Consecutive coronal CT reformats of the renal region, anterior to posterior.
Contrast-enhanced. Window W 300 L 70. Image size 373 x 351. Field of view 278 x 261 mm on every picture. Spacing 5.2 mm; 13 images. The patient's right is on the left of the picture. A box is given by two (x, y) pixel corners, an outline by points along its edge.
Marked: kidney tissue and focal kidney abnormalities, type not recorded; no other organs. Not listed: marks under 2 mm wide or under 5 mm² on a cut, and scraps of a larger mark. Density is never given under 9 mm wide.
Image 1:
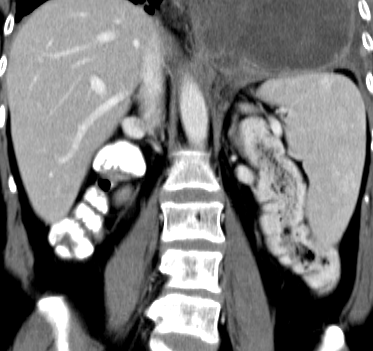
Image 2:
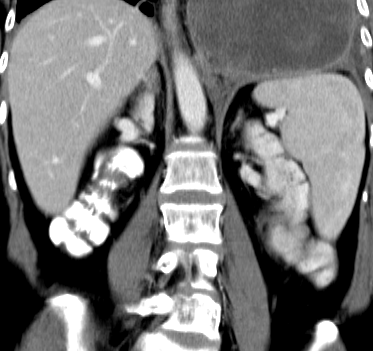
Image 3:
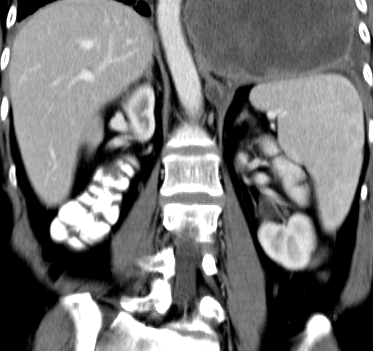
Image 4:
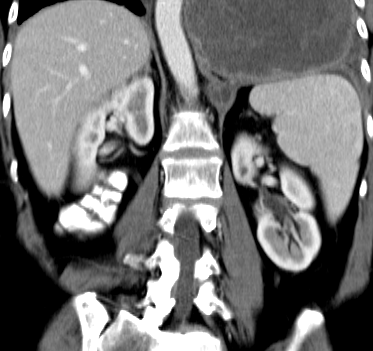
The left kidney comes into view on image 2. The right kidney comes into view on image 2. No focal abnormality is marked on images 1 to 4.
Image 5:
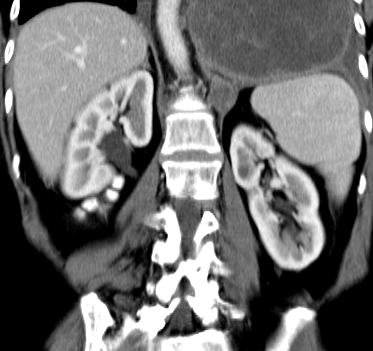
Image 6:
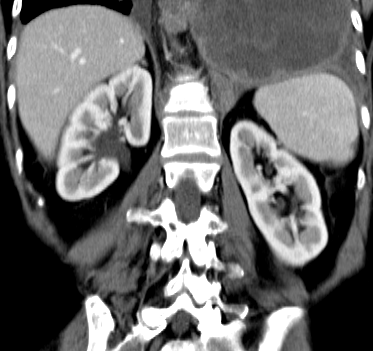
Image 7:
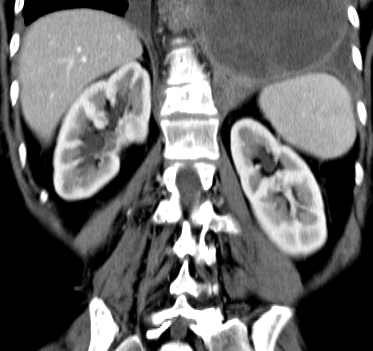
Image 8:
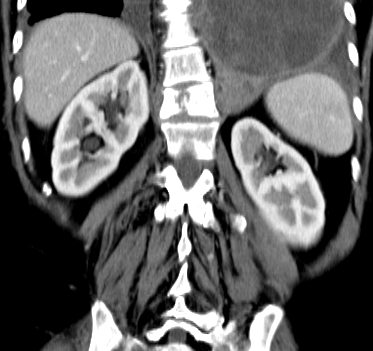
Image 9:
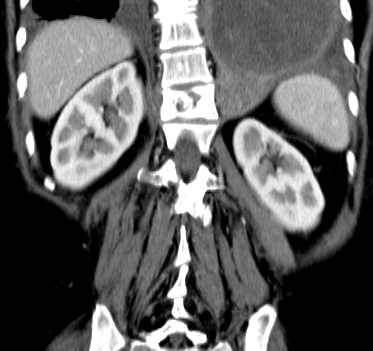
On image 9, right kidney (48, 59)-(146, 192) and left kidney (231, 116)-(326, 234). No focal abnormality is marked on images 5 to 9.
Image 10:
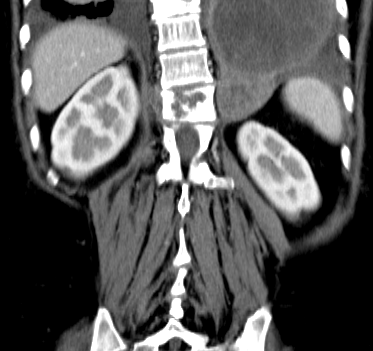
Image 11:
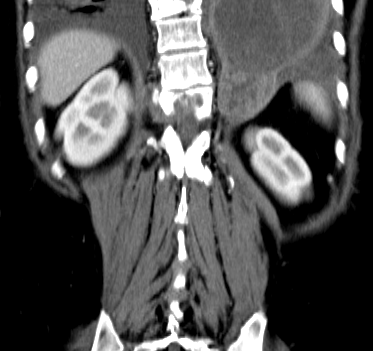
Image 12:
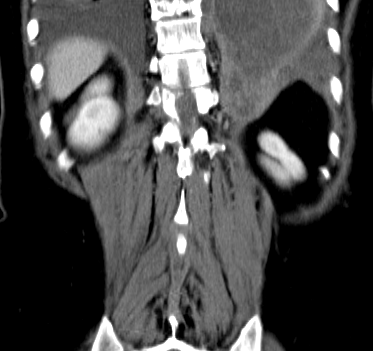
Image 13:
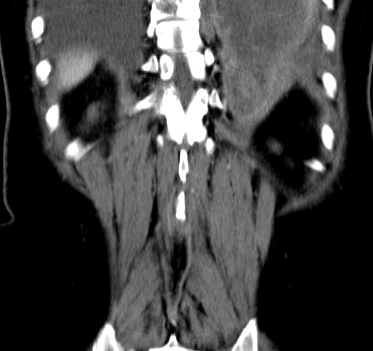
Images 10 to 13: no focal abnormality recorded. Left kidney: last seen on image 12. Right kidney: last seen on image 12.
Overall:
The right kidney measures about 11.5 cm from pole to pole (tissue volume about 150 mL), with no marked focal abnormalities.
Left kidney: about 12.5 cm long, about 140 mL of kidney tissue, no marked focal abnormalities.